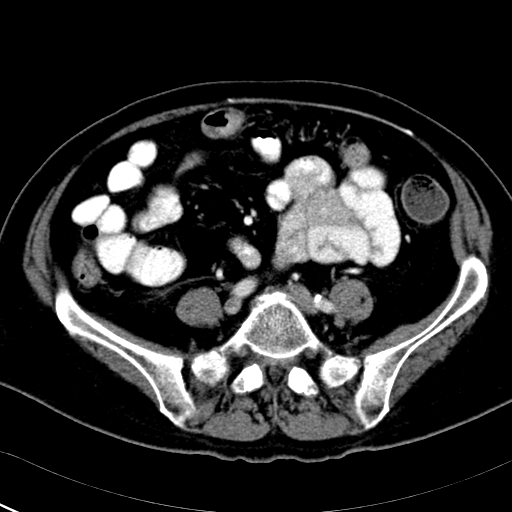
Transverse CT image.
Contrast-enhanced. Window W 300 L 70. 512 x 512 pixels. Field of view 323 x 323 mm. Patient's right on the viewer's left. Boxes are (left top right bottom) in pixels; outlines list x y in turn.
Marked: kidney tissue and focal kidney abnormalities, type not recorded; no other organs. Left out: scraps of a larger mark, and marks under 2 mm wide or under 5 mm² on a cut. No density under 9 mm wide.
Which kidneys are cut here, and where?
The slice lies below the level of the kidneys, by about 5 cm; no kidney tissue is cut.
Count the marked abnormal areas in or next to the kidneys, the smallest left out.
None.